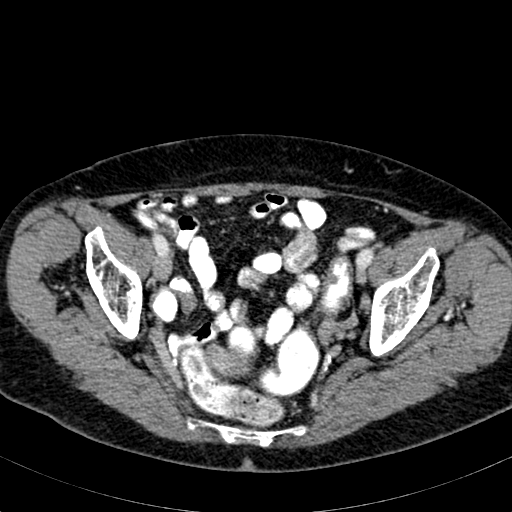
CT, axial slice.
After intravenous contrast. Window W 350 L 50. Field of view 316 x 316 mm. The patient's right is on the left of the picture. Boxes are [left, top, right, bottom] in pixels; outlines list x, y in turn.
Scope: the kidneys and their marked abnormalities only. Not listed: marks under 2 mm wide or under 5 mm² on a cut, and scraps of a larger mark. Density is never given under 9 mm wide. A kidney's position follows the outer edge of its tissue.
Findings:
The slice lies below the level of the kidneys, by about 13 cm; no kidney tissue is cut.